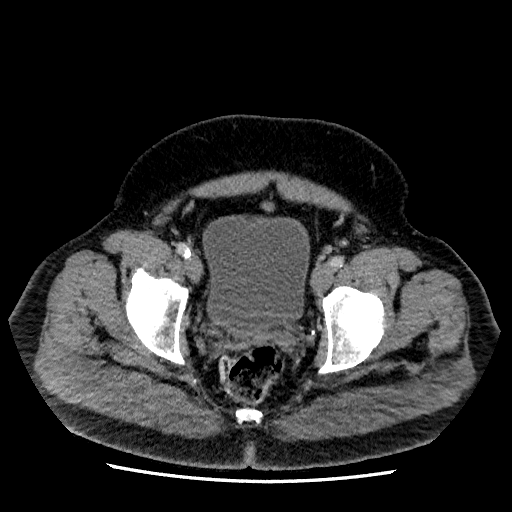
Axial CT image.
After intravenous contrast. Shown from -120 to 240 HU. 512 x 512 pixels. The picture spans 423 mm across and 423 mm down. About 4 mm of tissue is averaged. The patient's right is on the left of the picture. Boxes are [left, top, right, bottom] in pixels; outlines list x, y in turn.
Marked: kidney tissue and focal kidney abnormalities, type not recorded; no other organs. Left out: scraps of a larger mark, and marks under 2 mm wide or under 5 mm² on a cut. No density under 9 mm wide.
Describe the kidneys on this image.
The slice lies below the level of the kidneys, by about 12 cm; no kidney tissue is cut.